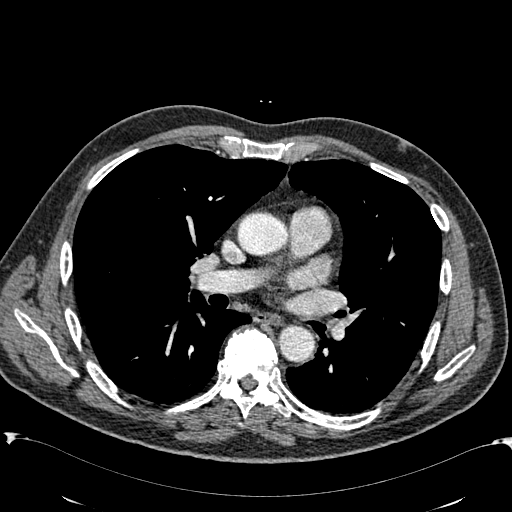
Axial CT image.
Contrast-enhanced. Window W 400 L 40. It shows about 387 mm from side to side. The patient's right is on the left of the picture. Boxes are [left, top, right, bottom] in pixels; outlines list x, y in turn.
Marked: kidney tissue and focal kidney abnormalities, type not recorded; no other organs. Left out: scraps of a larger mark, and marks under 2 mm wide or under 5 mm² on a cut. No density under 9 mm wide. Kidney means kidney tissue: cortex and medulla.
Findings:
This slice is about 13 cm above the level of the kidneys and shows no kidney.